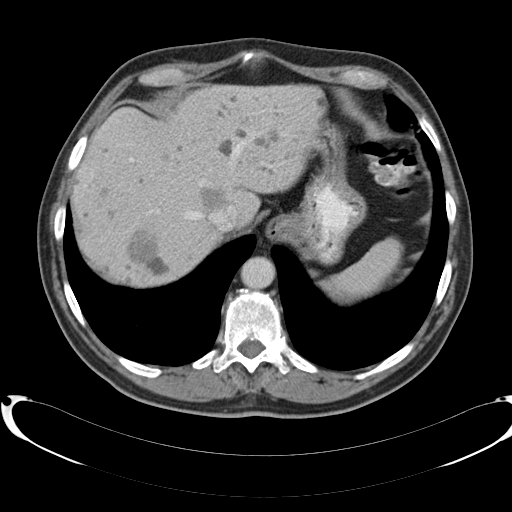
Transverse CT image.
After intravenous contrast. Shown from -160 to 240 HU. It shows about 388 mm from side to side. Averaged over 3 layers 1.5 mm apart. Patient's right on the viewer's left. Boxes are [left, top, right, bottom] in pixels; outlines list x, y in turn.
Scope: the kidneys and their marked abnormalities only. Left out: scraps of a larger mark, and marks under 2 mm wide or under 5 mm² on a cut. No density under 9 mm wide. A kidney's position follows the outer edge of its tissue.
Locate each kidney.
The slice lies above the level of the kidneys, by roughly 6 cm; no kidney tissue is cut.
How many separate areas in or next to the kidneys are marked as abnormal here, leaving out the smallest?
None.